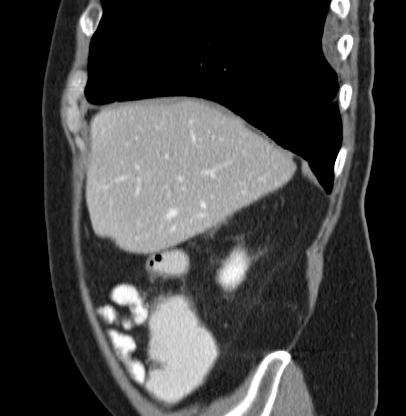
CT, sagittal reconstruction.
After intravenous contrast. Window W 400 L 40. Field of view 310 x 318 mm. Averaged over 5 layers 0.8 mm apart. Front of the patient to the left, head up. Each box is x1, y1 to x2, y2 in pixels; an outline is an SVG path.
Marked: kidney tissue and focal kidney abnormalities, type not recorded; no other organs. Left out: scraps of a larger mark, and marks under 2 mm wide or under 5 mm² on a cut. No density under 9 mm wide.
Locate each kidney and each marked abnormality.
Right kidney x1=218 y1=249 x2=249 y2=289.
The right kidney shows no marked focal lesion here.